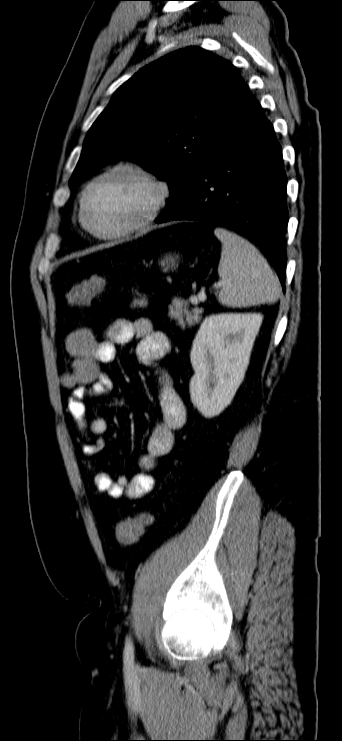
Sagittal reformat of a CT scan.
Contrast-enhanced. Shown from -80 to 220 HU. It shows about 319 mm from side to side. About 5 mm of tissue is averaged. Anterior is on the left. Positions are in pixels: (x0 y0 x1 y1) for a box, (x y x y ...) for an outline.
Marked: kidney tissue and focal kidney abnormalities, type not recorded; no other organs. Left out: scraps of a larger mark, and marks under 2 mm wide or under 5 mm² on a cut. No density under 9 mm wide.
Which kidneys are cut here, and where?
Left kidney tissue: outline (226 314 256 314 261 316 262 321 252 348 245 375 234 397 223 412 213 417 206 417 199 412 191 397 190 387 194 372 190 355 194 340 204 321 209 316).
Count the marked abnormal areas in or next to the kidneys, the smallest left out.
None.
The left kidney shows no marked abnormality here.